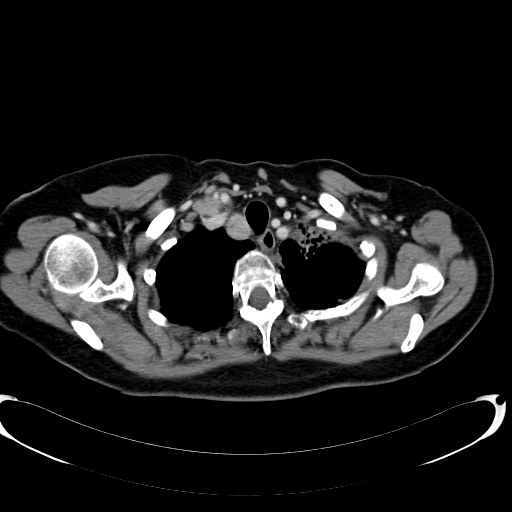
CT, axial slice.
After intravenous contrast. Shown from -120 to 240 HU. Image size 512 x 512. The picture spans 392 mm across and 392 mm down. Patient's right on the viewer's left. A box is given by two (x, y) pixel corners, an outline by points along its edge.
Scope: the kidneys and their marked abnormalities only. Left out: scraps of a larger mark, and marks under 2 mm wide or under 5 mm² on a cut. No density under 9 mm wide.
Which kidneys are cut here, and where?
This slice is about 24 cm above the level of the kidneys and shows no kidney.
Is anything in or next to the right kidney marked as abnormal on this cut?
No.
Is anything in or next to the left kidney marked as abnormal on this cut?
No.